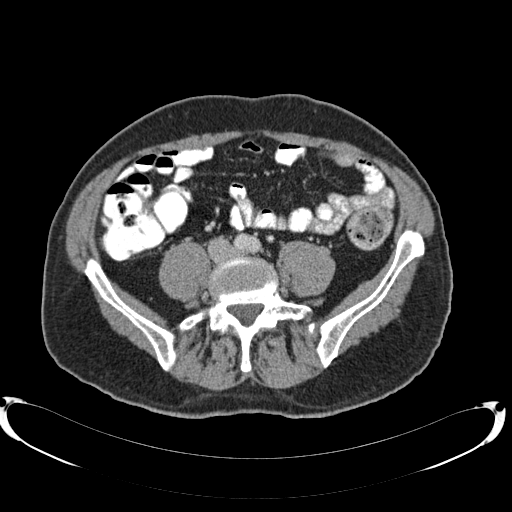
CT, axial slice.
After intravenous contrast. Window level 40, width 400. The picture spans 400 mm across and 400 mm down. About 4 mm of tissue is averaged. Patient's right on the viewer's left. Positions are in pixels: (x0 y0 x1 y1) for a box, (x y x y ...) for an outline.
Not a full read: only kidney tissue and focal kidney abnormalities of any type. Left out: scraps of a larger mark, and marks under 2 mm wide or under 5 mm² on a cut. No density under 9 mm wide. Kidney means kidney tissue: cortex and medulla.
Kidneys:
This slice is roughly 4 cm below the level of the kidneys and shows no kidney.